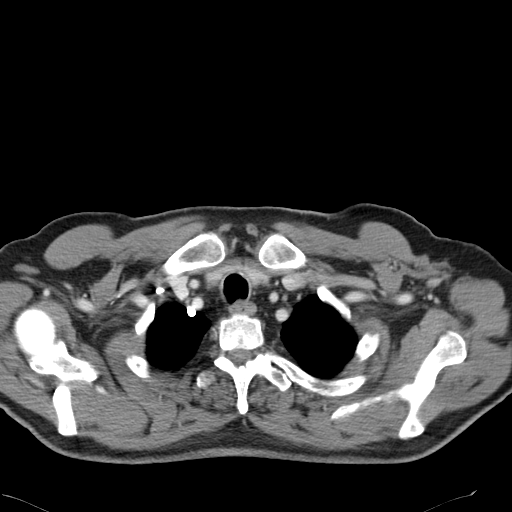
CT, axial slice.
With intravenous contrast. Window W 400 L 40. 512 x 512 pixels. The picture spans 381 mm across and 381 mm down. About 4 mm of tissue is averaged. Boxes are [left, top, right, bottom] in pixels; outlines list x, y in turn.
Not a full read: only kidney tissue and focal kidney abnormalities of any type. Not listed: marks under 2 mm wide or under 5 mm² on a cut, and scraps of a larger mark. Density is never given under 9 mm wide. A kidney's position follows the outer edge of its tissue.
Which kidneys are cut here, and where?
The slice lies above the level of the kidneys, by about 24 cm; no kidney tissue is cut.
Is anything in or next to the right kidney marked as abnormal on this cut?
No.
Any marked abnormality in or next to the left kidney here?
No.